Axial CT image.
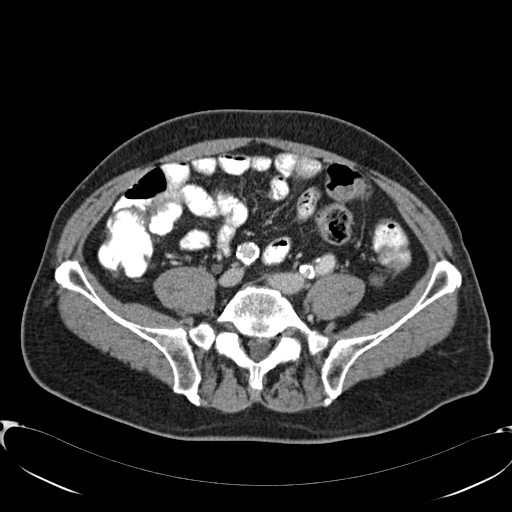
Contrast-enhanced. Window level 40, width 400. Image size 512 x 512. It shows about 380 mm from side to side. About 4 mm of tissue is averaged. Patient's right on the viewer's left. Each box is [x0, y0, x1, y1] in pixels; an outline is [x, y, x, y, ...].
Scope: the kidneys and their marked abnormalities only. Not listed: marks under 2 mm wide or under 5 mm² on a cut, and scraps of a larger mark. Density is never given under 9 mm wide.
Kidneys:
This slice is about 6 cm below the level of the kidney and shows no kidney.